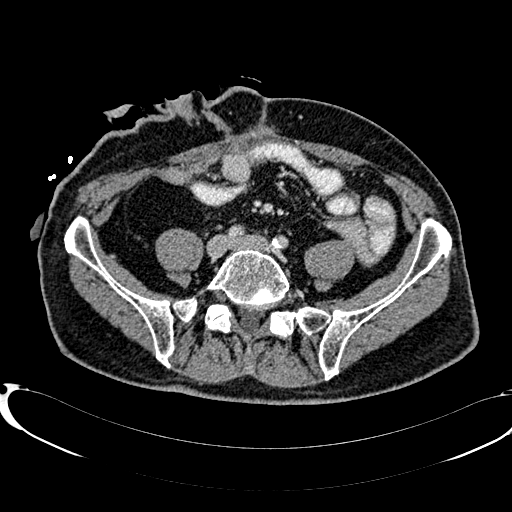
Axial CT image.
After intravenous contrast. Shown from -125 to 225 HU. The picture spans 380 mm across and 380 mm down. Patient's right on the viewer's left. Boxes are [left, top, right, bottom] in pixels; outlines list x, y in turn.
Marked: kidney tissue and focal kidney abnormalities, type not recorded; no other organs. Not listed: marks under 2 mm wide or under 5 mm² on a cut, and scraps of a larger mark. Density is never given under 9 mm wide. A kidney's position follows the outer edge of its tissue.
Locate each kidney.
No kidney is on this slice, which lies about 3 cm below the level of the kidney.
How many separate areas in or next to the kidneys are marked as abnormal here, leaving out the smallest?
None.